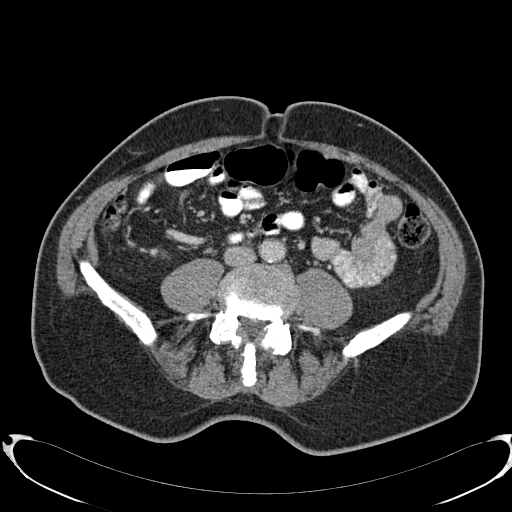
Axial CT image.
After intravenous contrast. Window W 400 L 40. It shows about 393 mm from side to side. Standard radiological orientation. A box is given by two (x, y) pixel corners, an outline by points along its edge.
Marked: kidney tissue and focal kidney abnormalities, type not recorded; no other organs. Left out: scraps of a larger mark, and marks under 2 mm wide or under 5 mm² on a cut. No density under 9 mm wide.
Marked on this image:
No kidney is on this slice, which lies less than 3 cm below the level of the kidneys.